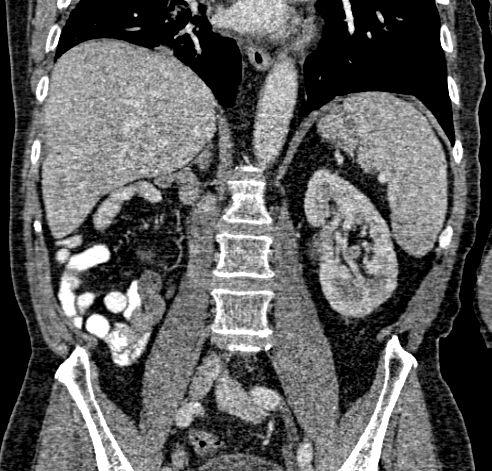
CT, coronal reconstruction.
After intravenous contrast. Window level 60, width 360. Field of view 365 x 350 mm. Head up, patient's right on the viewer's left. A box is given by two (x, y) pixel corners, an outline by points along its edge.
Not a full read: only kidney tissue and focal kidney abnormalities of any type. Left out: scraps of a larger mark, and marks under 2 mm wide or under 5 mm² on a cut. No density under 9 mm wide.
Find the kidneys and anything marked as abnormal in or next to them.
Right kidney tissue: (198, 195)-(216, 210), as outlined; it is close to the midline and possibly not kidney. Left kidney tissue: outline (317, 171) (330, 171) (339, 174) (365, 195) (379, 214) (383, 217) (390, 230) (398, 261) (398, 281) (395, 290) (391, 296) (379, 307) (364, 317) (345, 317) (338, 313) (328, 301) (324, 290) (321, 286) (320, 269) (315, 261) (323, 259) (324, 252) (323, 249) (320, 246) (314, 244) (314, 241) (318, 239) (332, 241) (335, 249) (340, 252) (341, 263) (351, 275) (356, 279) (362, 278) (367, 280) (371, 275) (371, 255) (373, 253) (373, 238) (370, 235) (369, 230) (364, 225) (345, 229) (345, 218) (339, 213) (336, 216) (330, 215) (320, 225) (312, 226) (309, 224) (305, 213) (305, 196) (309, 187) (310, 180) (313, 174).
Lesion of the left kidney, at (304, 243)-(325, 261); seen only at its margin on this cut.
No focal abnormality is marked in the right kidney on this image.